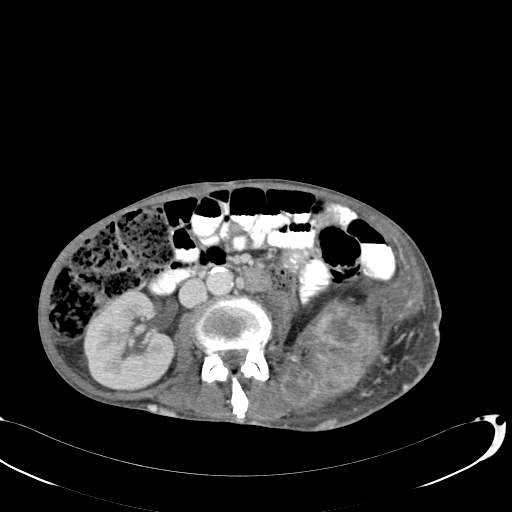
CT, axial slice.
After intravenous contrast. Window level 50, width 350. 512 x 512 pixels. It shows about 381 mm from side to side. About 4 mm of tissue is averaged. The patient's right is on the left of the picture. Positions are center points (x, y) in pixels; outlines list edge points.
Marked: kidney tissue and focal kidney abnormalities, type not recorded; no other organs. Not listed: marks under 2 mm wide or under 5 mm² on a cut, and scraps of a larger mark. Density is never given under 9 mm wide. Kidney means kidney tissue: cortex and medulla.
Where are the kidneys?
Right kidney tissue: outline (128, 291) (137, 291) (145, 295) (153, 304) (155, 309) (155, 316) (150, 318) (138, 316) (134, 317) (131, 320) (133, 323) (129, 332) (129, 336) (126, 343) (126, 349) (121, 355) (121, 358) (123, 360) (125, 360) (132, 354) (145, 356) (148, 351) (147, 344) (154, 334) (162, 334) (168, 336) (172, 340) (174, 349) (169, 366) (165, 373) (159, 379) (148, 385) (144, 385) (136, 389) (124, 391) (120, 389) (112, 389) (95, 379) (90, 369) (88, 355) (86, 354) (85, 339) (91, 323), at the level of its mid portion. There is no left kidney.
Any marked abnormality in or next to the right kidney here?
No. No focal abnormality is marked in the right kidney on this image.
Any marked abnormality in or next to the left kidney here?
No.